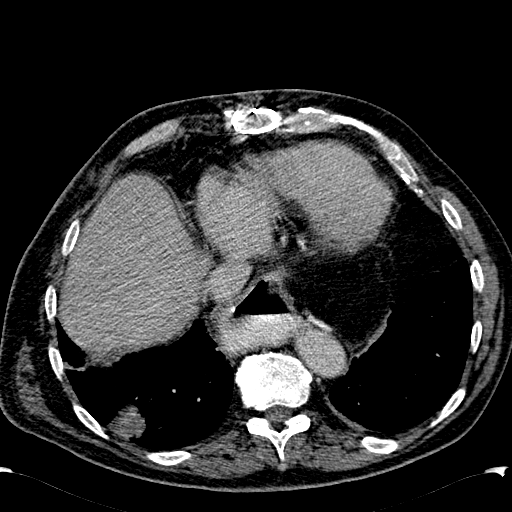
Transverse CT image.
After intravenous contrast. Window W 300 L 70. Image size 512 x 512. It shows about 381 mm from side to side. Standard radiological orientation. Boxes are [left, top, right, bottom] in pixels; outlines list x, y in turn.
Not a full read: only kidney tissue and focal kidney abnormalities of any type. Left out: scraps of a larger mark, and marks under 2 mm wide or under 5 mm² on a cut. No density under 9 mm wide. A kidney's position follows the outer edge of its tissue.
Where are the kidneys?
The slice lies above the level of the kidneys, by roughly 5 cm; no kidney tissue is cut.
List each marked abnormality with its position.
None.